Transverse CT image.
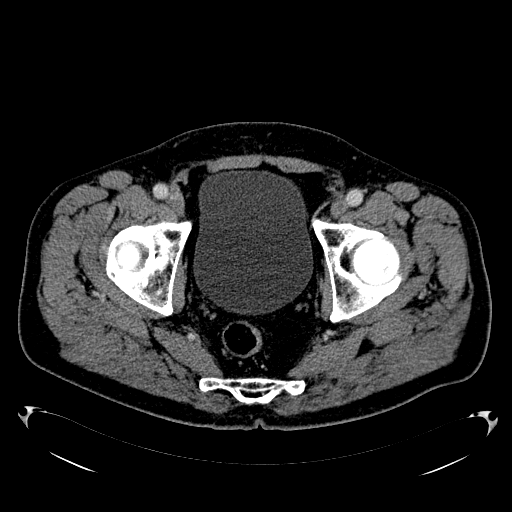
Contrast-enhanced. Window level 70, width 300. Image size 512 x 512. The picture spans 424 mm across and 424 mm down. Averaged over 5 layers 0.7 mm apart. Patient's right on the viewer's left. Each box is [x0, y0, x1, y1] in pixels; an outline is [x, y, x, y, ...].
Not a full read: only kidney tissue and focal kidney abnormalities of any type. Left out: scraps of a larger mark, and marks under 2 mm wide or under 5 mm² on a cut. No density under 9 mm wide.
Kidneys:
The slice lies below the level of the kidney, by roughly 16 cm; no kidney tissue is cut.